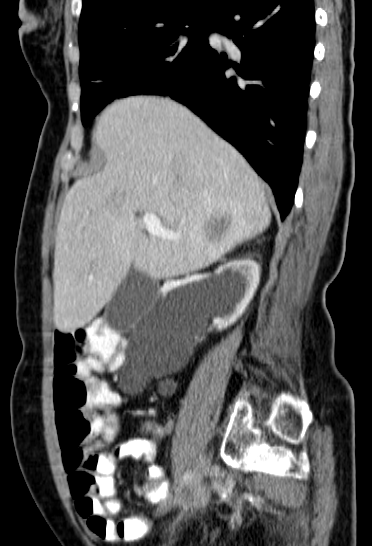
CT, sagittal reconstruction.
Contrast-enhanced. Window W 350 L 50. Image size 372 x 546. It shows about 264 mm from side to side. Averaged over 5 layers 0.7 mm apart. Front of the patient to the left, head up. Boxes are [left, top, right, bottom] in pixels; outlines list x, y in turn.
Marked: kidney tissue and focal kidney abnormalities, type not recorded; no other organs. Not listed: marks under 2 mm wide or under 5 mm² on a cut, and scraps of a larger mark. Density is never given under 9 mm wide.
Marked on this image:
The right renal parenchyma is at [210, 257, 262, 331].
No focal abnormality is marked in the right kidney on this image.